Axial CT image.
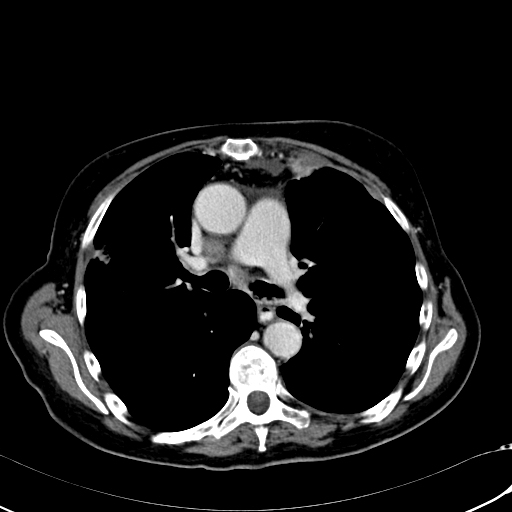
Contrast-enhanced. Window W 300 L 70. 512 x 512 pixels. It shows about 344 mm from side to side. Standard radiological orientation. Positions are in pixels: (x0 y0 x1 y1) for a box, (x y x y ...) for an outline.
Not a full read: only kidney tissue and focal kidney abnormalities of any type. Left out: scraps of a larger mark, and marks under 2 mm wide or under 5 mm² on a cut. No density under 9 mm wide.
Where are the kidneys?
This slice is about 14 cm above the level of the kidneys and shows no kidney.
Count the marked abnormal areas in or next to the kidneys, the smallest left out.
None.